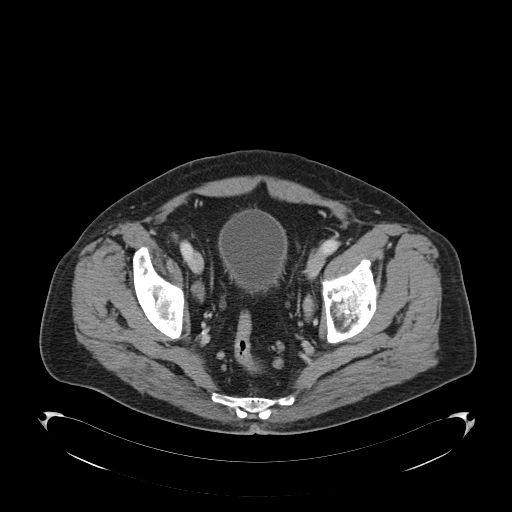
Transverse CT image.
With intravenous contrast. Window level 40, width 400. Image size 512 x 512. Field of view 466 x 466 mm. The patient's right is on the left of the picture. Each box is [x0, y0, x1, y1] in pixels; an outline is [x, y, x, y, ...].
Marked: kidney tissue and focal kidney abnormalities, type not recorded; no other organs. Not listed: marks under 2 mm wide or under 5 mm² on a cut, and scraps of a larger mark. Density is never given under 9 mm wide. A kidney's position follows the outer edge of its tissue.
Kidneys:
The slice lies below the level of the kidneys, by about 17 cm; no kidney tissue is cut.